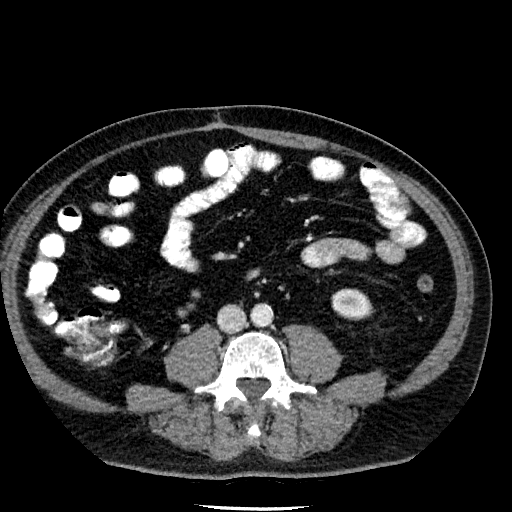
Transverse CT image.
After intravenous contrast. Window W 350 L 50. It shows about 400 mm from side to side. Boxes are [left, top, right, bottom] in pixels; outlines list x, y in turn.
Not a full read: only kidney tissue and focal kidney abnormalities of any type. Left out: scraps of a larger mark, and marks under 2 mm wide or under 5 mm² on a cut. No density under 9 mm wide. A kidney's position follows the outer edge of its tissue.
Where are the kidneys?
The right kidney is not seen on this cut. Left kidney tissue: outline [342, 290, 355, 290, 362, 294, 369, 302, 368, 313, 362, 317, 352, 318, 349, 316, 343, 315, 336, 311, 333, 306, 333, 296, 337, 292], at the level of its lower pole.
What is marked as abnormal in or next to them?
No focal abnormality is marked in the left kidney on this image.